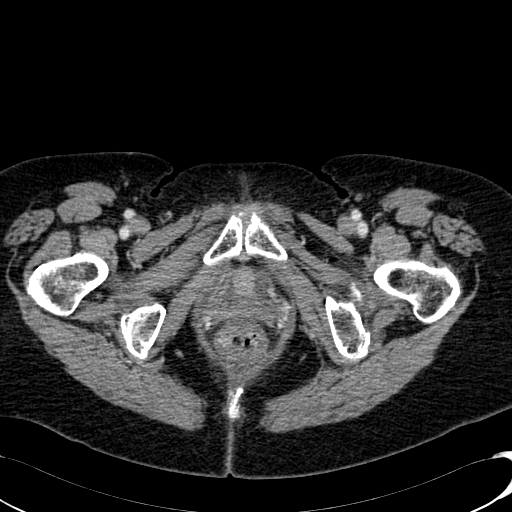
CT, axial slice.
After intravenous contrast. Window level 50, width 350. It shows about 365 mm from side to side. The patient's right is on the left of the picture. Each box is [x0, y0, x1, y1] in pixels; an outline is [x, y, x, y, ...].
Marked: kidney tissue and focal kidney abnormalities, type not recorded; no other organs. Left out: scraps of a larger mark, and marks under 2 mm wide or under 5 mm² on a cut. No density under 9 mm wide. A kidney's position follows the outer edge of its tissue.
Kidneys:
The slice lies below the level of the kidneys, by roughly 17 cm; no kidney tissue is cut.